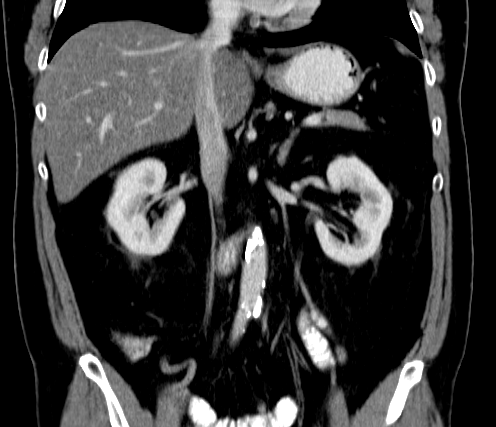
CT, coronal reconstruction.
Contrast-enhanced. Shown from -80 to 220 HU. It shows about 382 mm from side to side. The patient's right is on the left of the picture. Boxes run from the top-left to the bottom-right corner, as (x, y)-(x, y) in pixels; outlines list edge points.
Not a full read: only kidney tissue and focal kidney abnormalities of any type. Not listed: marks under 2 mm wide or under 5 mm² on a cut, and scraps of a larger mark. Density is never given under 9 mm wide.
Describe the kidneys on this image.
The right renal parenchyma is at (105, 157)-(187, 257). The left renal parenchyma is at (313, 155)-(395, 266).
Right renal lesion, at (171, 195)-(179, 207); only its edge is cut here.
No focal abnormality is marked in the left kidney on this image.